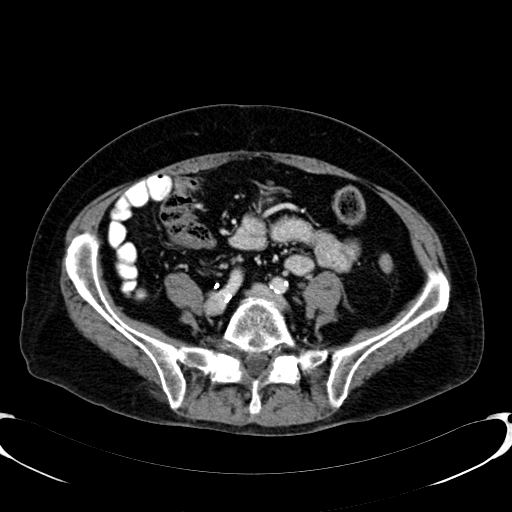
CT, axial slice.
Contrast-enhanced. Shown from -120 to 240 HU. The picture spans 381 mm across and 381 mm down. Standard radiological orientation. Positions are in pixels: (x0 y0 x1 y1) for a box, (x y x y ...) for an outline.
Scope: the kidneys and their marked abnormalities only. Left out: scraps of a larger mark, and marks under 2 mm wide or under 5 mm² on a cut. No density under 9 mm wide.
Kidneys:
The slice lies below the level of the kidney, by less than 3 cm; no kidney tissue is cut.